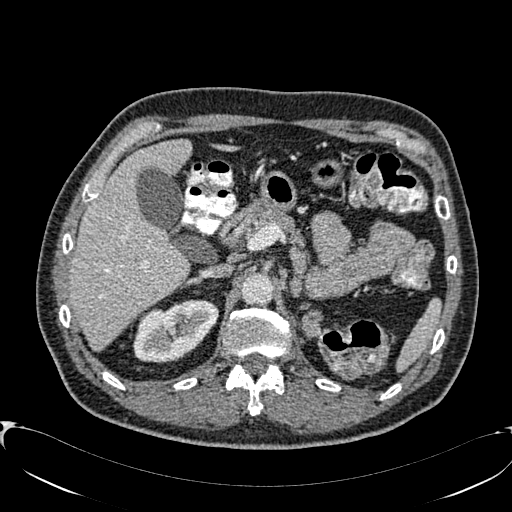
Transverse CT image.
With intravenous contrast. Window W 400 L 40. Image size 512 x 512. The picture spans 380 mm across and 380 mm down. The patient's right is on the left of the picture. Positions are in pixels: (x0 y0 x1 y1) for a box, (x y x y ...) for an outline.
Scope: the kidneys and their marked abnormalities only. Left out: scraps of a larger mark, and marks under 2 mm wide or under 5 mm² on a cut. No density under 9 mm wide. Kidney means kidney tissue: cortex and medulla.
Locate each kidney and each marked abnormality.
Right kidney (133 299 220 363), cut through its upper pole. The left renal fossa holds no kidney.
No focal abnormality is marked in the right kidney on this image.